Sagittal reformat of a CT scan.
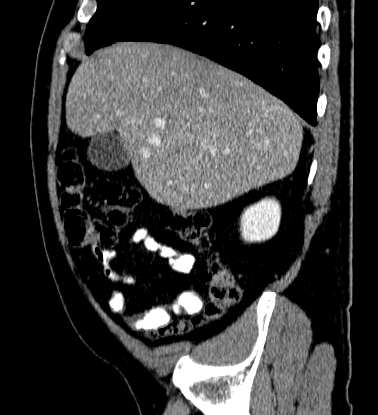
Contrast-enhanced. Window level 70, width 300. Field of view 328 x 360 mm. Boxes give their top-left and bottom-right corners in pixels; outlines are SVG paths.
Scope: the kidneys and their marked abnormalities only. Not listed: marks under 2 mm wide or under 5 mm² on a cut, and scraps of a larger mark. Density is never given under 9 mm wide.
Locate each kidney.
Right kidney x1=237 y1=197 x2=284 y2=244.
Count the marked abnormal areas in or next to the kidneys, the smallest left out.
None.
No lesion is recorded in the right kidney on this cut.